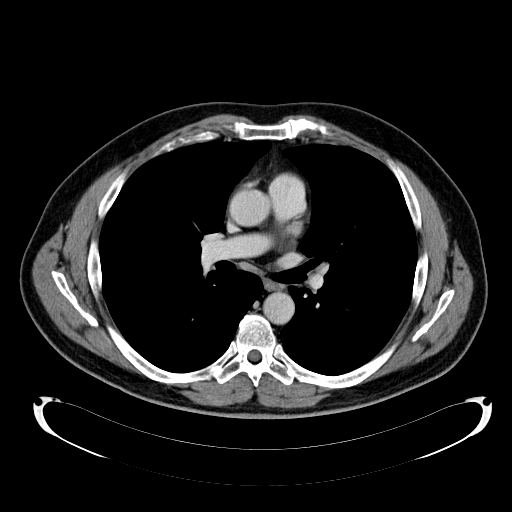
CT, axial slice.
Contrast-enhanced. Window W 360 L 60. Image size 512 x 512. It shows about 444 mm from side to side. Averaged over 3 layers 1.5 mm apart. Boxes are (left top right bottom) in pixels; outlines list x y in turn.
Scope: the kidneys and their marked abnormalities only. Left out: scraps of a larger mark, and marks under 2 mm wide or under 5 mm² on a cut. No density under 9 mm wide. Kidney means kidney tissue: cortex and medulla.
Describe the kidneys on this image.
This slice is about 16 cm above the level of the kidneys and shows no kidney.